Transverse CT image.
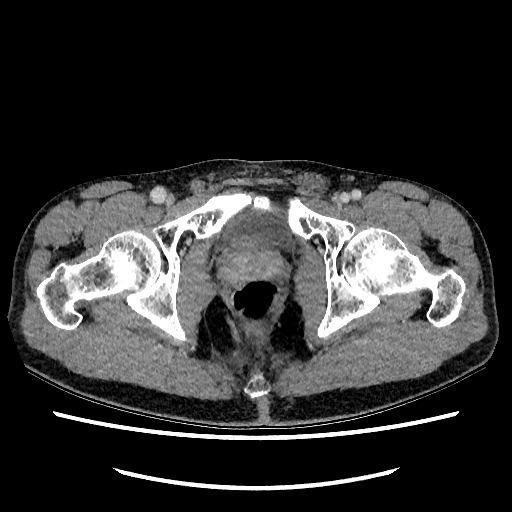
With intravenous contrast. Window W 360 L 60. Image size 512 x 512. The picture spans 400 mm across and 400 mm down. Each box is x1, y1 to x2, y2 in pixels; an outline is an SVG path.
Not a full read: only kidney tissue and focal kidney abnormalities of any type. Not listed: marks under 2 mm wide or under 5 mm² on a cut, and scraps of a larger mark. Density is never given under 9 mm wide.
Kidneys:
No kidney is on this slice, which lies about 21 cm below the level of the kidneys.